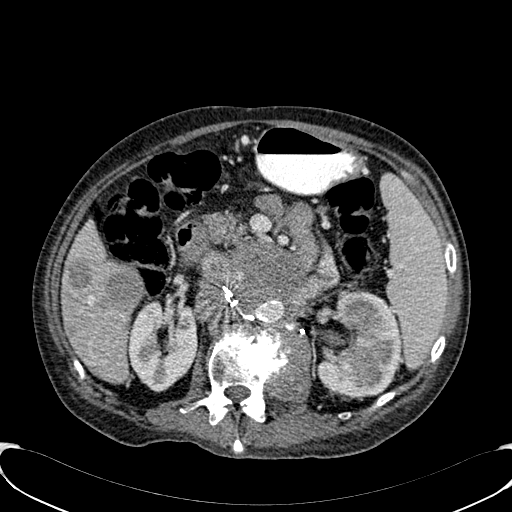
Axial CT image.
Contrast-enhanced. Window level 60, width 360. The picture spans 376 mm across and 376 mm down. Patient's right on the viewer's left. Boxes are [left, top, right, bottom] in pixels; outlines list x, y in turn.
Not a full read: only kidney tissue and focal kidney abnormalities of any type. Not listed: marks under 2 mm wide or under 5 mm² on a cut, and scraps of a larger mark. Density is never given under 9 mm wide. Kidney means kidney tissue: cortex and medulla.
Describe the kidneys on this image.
Right kidney tissue: outline [153, 304, 159, 304, 162, 311, 161, 327, 157, 330, 156, 335, 156, 344, 159, 345, 163, 357, 166, 357, 175, 349, 173, 341, 175, 337, 174, 334, 178, 326, 181, 314, 187, 308, 191, 308, 192, 310, 196, 323, 197, 333, 197, 353, 193, 363, 182, 377, 162, 391, 152, 390, 138, 376, 133, 367, 130, 354, 130, 335, 134, 323, 143, 309, 147, 305]; the slice crosses its mid portion. Left kidney tissue: outline [350, 293, 368, 293, 369, 295, 379, 297, 383, 300, 393, 315, 399, 330, 400, 357, 398, 366, 397, 368, 395, 368, 392, 380, 385, 389, 372, 395, 352, 396, 345, 392, 339, 392, 326, 387, 319, 378, 318, 367, 321, 363, 328, 361, 332, 364, 340, 365, 342, 368, 346, 362, 354, 361, 358, 356, 357, 345, 359, 334, 356, 329, 345, 325, 337, 312, 337, 305, 339, 300, 344, 295], cut through its mid portion.
No focal abnormality is marked in either kidney on this image.